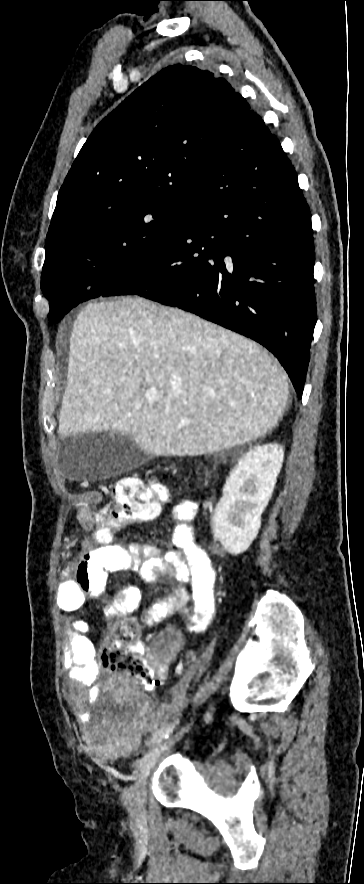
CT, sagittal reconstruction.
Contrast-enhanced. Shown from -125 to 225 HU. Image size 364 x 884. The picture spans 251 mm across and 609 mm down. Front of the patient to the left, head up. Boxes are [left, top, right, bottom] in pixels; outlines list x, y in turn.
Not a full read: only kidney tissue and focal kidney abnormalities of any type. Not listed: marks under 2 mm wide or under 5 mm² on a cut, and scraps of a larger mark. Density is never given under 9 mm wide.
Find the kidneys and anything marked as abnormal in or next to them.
Right kidney tissue: [213, 442, 284, 556].
The right kidney shows no marked focal lesion here.